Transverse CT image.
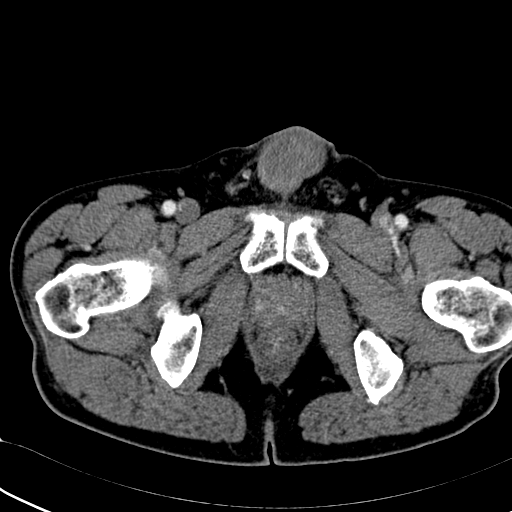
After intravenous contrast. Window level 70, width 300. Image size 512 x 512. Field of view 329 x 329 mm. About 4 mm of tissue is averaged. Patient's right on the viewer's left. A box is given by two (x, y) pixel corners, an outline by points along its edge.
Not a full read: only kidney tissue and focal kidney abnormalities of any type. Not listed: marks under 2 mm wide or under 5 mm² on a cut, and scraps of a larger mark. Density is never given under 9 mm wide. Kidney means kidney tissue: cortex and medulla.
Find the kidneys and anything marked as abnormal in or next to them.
The slice lies below the level of the kidney, by about 21 cm; no kidney tissue is cut.